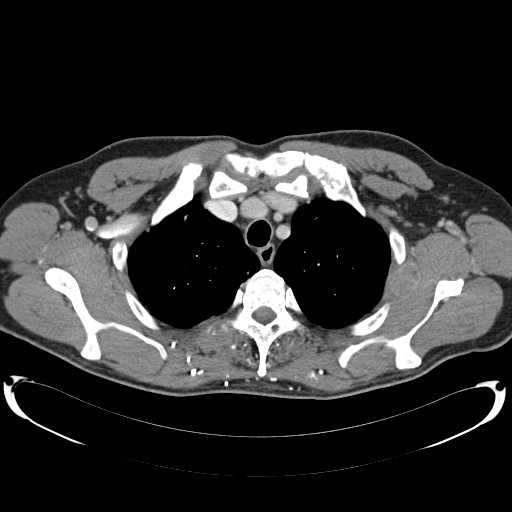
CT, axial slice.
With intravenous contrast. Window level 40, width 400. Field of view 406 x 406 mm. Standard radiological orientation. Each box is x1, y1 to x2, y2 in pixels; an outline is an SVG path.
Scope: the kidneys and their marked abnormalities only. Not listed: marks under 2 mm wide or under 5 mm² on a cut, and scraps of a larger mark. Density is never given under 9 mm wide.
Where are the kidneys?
The slice lies above the level of the kidneys, by roughly 25 cm; no kidney tissue is cut.
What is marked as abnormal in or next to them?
None.